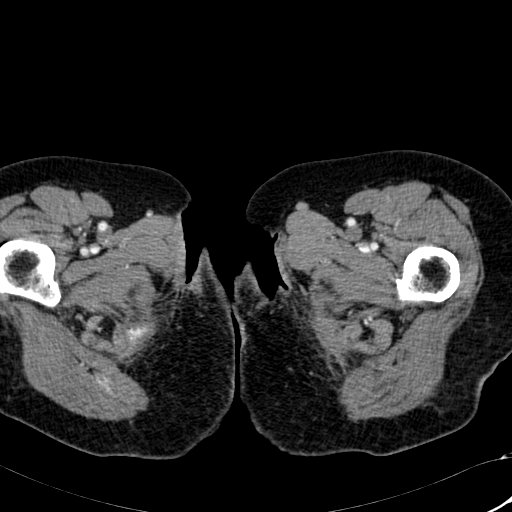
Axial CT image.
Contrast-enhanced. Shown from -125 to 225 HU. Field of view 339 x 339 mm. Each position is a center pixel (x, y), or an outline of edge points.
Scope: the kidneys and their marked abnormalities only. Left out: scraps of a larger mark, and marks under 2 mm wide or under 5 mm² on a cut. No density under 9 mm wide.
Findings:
This slice is about 24 cm below the level of the kidney and shows no kidney.